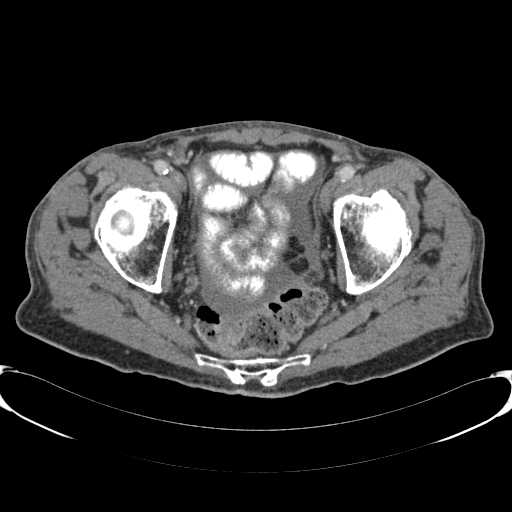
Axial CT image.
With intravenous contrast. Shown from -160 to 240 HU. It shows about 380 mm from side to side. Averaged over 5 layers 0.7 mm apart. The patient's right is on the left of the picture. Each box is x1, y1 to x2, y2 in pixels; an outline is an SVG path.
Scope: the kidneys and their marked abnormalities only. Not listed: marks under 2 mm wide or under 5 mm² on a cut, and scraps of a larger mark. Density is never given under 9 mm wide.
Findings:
No kidney is on this slice, which lies roughly 17 cm below the level of the kidneys.